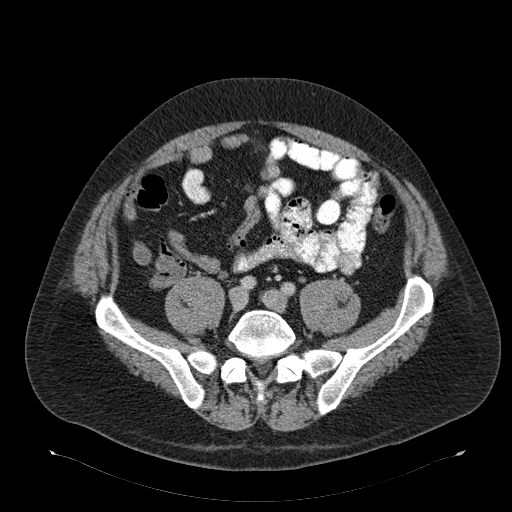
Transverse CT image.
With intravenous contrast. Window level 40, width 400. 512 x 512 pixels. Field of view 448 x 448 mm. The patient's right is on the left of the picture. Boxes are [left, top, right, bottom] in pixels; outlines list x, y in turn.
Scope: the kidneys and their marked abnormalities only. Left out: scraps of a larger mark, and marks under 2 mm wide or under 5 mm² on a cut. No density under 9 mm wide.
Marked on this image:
No kidney is on this slice, which lies roughly 8 cm below the level of the kidneys.